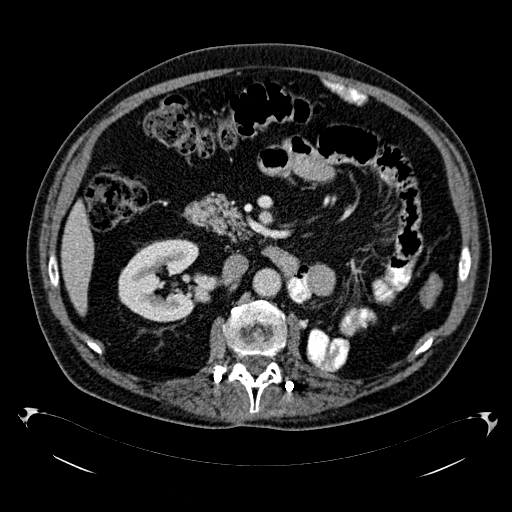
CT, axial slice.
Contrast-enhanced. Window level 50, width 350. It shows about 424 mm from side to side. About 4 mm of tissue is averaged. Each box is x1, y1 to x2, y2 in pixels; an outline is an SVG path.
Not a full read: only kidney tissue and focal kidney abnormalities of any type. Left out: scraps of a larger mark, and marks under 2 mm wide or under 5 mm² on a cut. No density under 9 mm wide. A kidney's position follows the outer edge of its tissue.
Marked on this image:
Right kidney tissue: x1=116 y1=240 x2=200 y2=323, at the level of its mid portion. The left renal fossa holds no kidney.
The right kidney shows no marked lesion here.